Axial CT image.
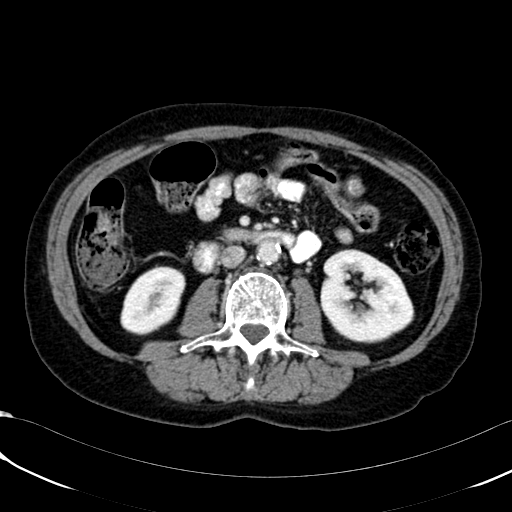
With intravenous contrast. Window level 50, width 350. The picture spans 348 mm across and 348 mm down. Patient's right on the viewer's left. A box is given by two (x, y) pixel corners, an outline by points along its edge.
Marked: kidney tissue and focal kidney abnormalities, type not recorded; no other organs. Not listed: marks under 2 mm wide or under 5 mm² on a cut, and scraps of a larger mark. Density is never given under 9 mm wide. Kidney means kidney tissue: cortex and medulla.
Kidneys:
Right kidney tissue: outline (159, 267) (173, 268) (177, 270) (184, 278) (184, 287) (180, 294) (178, 311) (170, 321) (161, 326) (157, 330) (143, 334) (133, 333) (122, 324) (122, 312) (125, 297) (133, 284) (140, 277) (149, 271), cut through its lower third. Left kidney tissue: outline (347, 250) (355, 250) (363, 253) (368, 253) (369, 255) (371, 255) (371, 258) (375, 259) (391, 269) (398, 277) (403, 286) (405, 286) (405, 291) (408, 293) (408, 296) (413, 305) (413, 317) (404, 328) (379, 340) (357, 341) (345, 337) (333, 326) (328, 316) (324, 313) (324, 310) (321, 306) (321, 288) (328, 280) (328, 276) (326, 273) (324, 273) (324, 264) (328, 260) (328, 258) (330, 259) (336, 253).
No focal abnormality is marked in either kidney on this image.